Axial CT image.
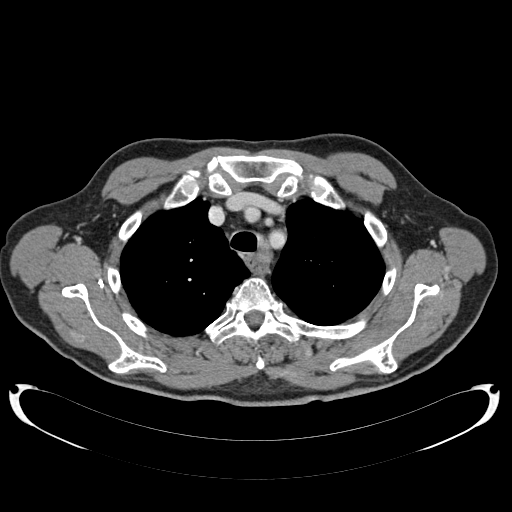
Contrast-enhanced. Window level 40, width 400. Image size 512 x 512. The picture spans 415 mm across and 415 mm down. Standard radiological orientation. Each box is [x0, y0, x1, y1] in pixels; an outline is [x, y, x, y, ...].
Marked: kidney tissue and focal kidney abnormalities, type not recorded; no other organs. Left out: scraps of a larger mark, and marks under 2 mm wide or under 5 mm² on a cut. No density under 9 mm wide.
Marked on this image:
No kidney is on this slice, which lies about 20 cm above the level of the kidneys.